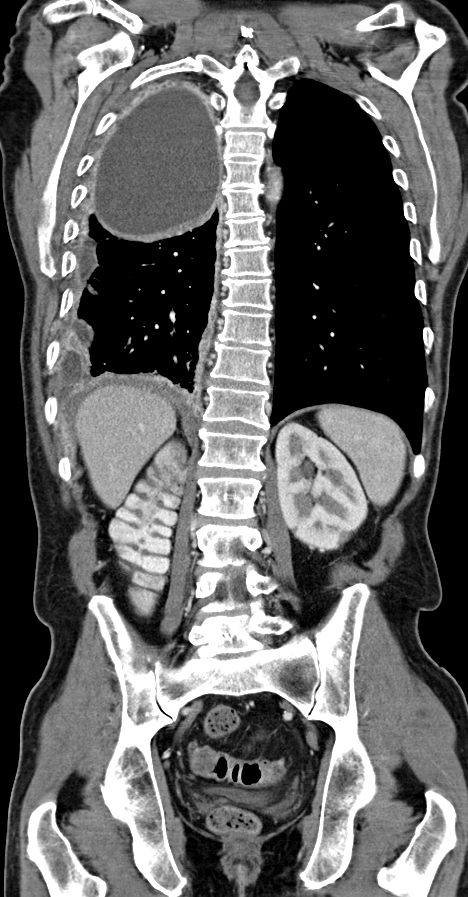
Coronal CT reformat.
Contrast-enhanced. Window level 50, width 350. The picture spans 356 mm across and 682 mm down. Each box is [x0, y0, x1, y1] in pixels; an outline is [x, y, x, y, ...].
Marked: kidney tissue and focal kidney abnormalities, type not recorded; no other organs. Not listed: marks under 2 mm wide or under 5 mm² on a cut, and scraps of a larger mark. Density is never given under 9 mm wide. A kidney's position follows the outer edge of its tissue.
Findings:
There is no right kidney. Left kidney tissue: outline [289, 422, 298, 422, 302, 424, 313, 431, 318, 436, 328, 440, 334, 445, 353, 468, 363, 489, 363, 493, 366, 497, 367, 515, 364, 521, 353, 533, 340, 532, 340, 538, 342, 543, 335, 549, 322, 551, 310, 547, 293, 533, 284, 519, 280, 504, 278, 488, 276, 443, 280, 430].
Focal abnormality of the left kidney, at [292, 526, 299, 531]; under 5 mm on this cut. Focal abnormality of the left kidney, lateral lower third, 9 x 7 mm, at [338, 530, 352, 541].